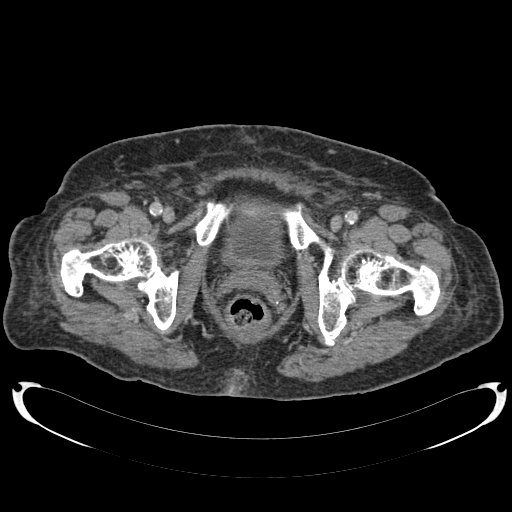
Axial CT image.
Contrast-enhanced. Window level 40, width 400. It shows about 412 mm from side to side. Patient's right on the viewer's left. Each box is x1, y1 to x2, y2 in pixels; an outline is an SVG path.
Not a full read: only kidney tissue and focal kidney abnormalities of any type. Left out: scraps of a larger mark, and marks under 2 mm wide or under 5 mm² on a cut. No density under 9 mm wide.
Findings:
This slice is about 17 cm below the level of the kidneys and shows no kidney.